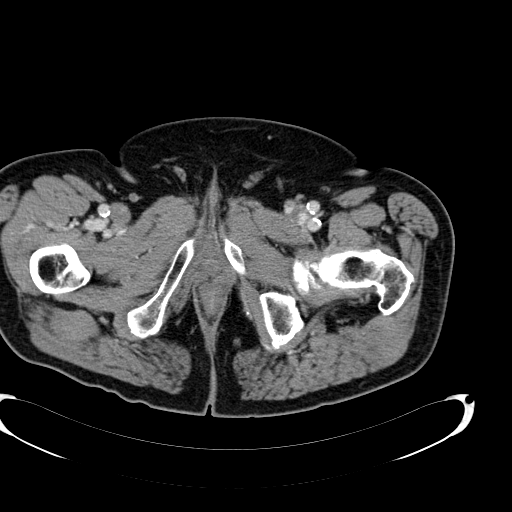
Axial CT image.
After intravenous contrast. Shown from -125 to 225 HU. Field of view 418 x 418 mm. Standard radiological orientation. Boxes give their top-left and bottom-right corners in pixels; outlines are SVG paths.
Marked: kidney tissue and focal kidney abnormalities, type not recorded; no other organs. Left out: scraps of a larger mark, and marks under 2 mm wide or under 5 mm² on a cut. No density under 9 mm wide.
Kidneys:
This slice is roughly 19 cm below the level of the kidneys and shows no kidney.